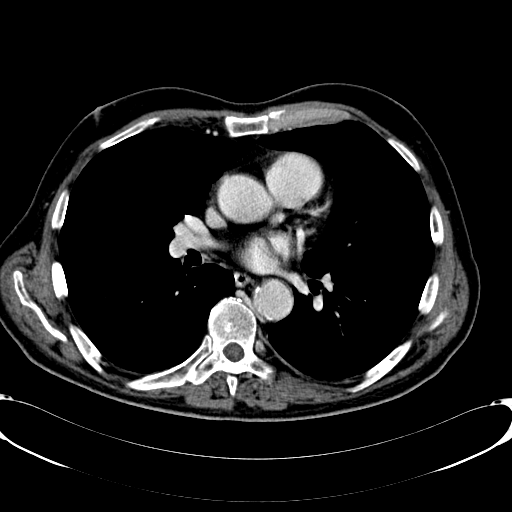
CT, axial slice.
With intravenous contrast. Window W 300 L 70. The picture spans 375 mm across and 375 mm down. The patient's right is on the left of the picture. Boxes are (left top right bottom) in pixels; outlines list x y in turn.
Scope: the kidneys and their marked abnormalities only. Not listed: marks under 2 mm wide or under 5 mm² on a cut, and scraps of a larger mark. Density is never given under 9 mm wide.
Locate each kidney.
This slice is roughly 13 cm above the level of the kidneys and shows no kidney.
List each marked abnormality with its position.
None.